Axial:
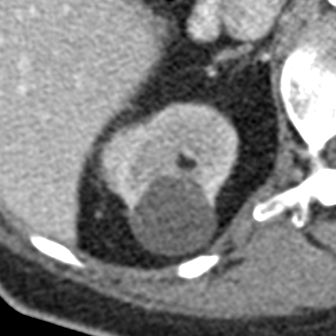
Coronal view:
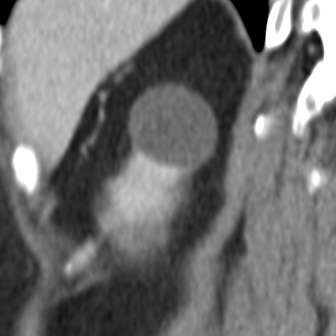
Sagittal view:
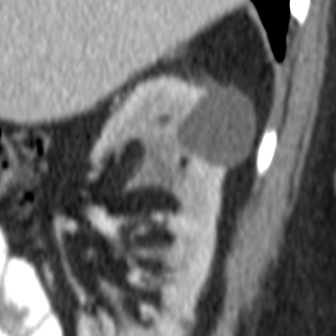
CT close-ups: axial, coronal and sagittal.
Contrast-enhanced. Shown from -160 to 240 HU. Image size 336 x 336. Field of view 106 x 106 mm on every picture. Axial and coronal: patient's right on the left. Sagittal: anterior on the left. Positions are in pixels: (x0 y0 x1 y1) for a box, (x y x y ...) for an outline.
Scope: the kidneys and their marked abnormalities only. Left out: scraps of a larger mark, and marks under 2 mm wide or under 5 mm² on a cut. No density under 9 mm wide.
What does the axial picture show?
Right kidney tissue: outline (175 106 202 106 220 115 228 123 230 130 237 138 237 161 230 167 226 178 215 193 215 205 213 207 203 200 202 192 195 183 189 183 182 177 159 176 151 184 149 190 136 208 131 208 130 204 124 198 117 195 106 184 104 178 104 153 108 141 117 127 122 123 154 116); the slice crosses its upper pole.
The right kidney has an abnormality of 28 x 24 mm, posterior part, at (126 174 219 255); mean about 10 HU, near water density, lower than the kidney tissue beside it (about 95 HU).
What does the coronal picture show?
Right kidney tissue: outline (132 144 136 144 150 158 175 166 181 171 182 176 172 215 164 228 162 237 160 239 147 240 142 252 139 254 131 253 128 243 125 240 113 238 110 232 104 227 110 209 110 199 125 170 126 161 131 156 130 146).
30 x 26 mm abnormality of the right kidney, upper pole, at (127 83 221 173).
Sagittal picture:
Right kidney tissue: in two parts, outline (191 154 198 154 208 162 219 164 224 171 224 178 215 250 208 276 192 319 180 323 180 327 187 331 187 335 78 335 80 321 88 325 97 326 140 325 145 322 145 316 154 314 158 309 163 294 167 250 172 225 178 198 189 168) and outline (172 74 180 74 188 81 205 82 207 84 206 95 178 128 176 138 181 146 181 154 150 154 137 144 129 144 116 153 104 154 98 159 93 159 91 156 96 147 97 140 108 126 115 112 129 98 130 93 138 88 139 83 154 77 164 77) (cut off by the picture's edge).
28 x 26 mm abnormality of the right kidney, posterior upper pole, at (174 80 257 170). Abnormality of the right kidney, at (177 319 190 332); smaller than 5 mm in this plane.
Axial (126 174 219 255), coronal (127 83 221 173) and sagittal (174 80 257 170) show the same abnormality: right kidney, posterior upper pole, 28 x 25 x 27 mm (transverse x AP x craniocaudal).